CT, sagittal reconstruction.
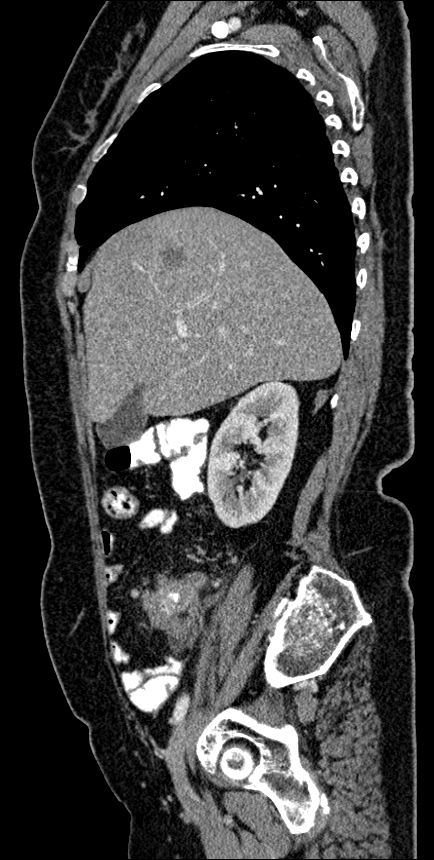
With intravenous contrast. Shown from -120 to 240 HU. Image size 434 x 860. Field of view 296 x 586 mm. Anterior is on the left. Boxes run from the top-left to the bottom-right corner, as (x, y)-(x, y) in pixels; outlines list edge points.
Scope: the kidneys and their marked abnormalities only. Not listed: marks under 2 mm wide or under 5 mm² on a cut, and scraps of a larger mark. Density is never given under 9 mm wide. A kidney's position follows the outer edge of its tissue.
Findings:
Right kidney tissue: outline (269, 381) (279, 381) (288, 384) (293, 387) (298, 397) (298, 434) (292, 466) (290, 468) (289, 475) (284, 481) (283, 487) (276, 501) (261, 521) (240, 528) (229, 528) (218, 519) (216, 509) (208, 493) (208, 466) (212, 442) (216, 436) (218, 429) (239, 401) (251, 391).